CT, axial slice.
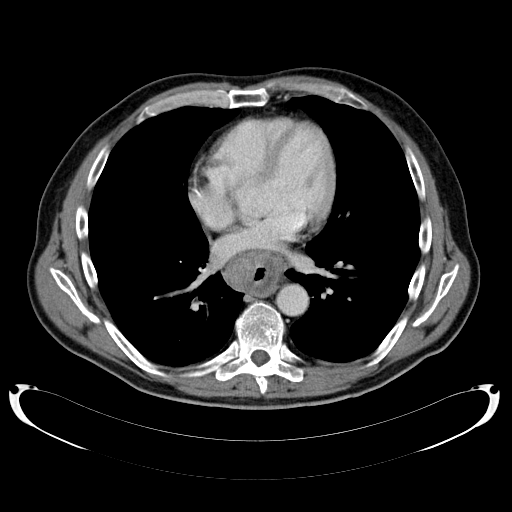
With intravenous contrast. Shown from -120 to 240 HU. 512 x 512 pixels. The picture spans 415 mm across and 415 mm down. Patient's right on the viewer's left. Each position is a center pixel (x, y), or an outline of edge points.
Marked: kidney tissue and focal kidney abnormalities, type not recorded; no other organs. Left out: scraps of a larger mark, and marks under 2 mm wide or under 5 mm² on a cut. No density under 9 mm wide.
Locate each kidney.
The slice lies above the level of the kidneys, by about 11 cm; no kidney tissue is cut.
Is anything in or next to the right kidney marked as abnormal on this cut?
No.
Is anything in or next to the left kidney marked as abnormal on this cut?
No.